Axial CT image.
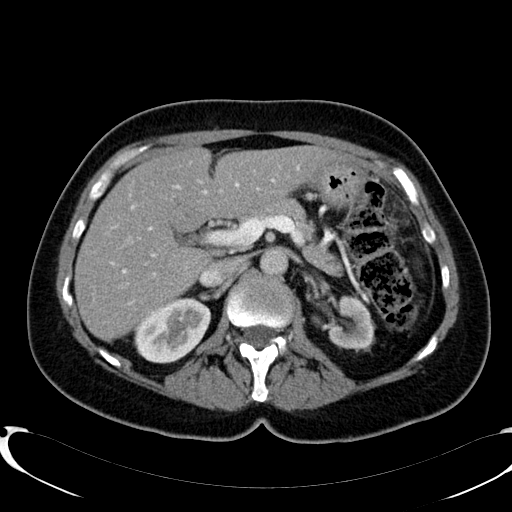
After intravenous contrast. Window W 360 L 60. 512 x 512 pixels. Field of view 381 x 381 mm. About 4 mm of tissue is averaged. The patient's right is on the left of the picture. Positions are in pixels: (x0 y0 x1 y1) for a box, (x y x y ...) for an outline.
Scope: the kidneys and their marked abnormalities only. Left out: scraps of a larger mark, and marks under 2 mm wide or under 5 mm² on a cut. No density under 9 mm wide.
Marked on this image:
Right kidney tissue: outline (185 298 188 298 189 300 198 301 210 310 210 324 208 325 207 331 204 334 202 340 187 355 173 362 155 363 146 360 138 352 136 344 138 327 140 326 142 321 155 310 162 308 169 302 184 300), at the level of its upper third. Left kidney tissue: outline (343 297 357 298 361 301 362 304 366 306 368 311 370 312 372 322 374 323 374 343 371 345 370 348 352 349 339 347 338 345 332 343 329 339 328 332 326 329 318 327 314 323 313 317 318 317 320 318 321 323 323 325 340 325 345 331 352 329 354 324 351 321 351 319 343 316 339 310 339 301), cut through its middle third.
No focal lesion is recorded in either kidney on this cut.